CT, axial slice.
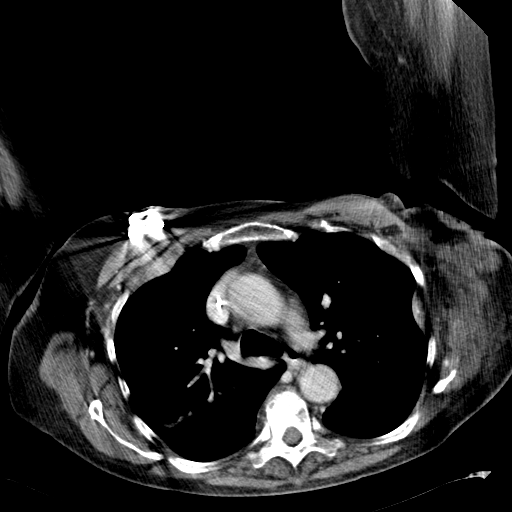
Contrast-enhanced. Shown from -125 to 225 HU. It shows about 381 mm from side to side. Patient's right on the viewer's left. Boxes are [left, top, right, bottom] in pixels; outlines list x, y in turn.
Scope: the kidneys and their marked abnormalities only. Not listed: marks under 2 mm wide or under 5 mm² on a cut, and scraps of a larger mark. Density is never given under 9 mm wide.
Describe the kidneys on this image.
No kidney is on this slice, which lies about 14 cm above the level of the kidneys.